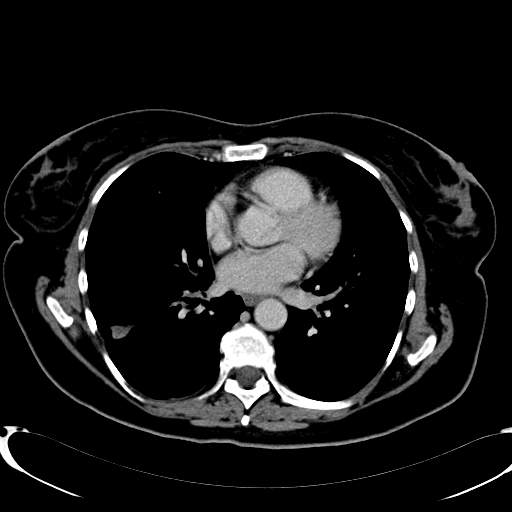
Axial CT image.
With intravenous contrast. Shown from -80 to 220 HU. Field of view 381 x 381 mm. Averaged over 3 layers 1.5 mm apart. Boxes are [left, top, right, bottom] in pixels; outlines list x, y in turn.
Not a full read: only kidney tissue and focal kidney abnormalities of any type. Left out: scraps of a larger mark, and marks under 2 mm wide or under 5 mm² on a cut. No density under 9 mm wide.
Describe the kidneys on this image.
No kidney is on this slice, which lies roughly 11 cm above the level of the kidneys.